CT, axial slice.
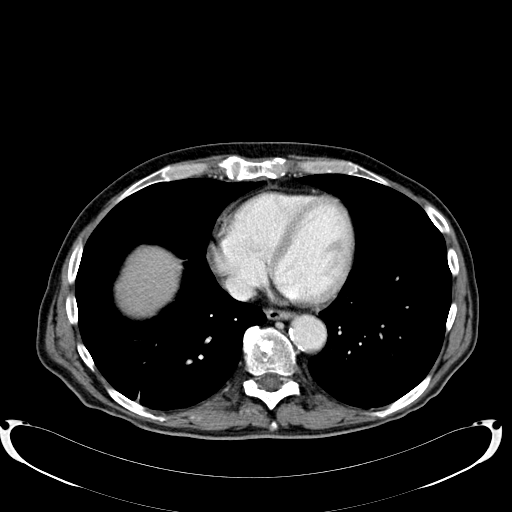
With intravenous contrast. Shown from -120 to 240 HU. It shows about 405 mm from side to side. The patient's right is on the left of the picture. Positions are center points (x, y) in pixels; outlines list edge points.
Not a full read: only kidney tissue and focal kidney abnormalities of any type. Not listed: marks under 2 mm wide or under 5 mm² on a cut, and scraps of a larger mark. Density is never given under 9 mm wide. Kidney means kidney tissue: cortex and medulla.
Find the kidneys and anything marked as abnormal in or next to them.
The slice lies above the level of the kidney, by roughly 10 cm; no kidney tissue is cut.